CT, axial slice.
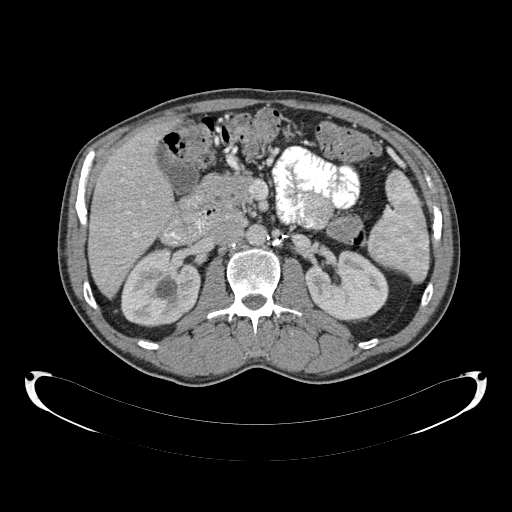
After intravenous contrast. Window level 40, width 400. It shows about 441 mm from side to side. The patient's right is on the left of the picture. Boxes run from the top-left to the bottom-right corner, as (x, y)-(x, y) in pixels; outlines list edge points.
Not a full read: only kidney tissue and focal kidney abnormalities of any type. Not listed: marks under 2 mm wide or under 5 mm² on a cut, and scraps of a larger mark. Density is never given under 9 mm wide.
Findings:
Right kidney (120, 248)-(203, 328). The left renal parenchyma is at (305, 249)-(390, 322).
No focal abnormality is marked in either kidney on this image.